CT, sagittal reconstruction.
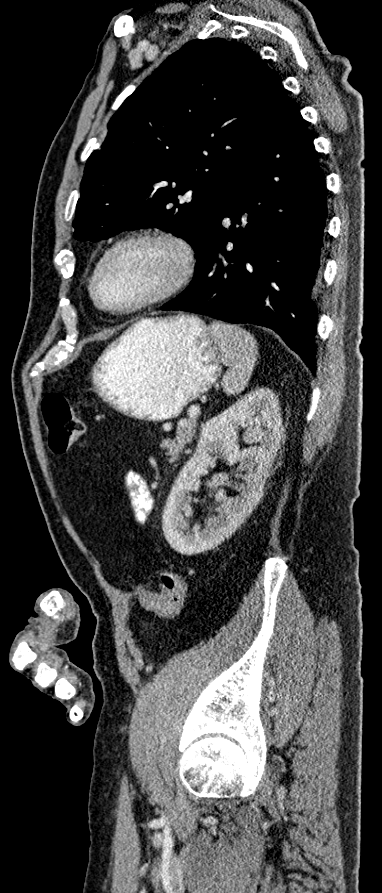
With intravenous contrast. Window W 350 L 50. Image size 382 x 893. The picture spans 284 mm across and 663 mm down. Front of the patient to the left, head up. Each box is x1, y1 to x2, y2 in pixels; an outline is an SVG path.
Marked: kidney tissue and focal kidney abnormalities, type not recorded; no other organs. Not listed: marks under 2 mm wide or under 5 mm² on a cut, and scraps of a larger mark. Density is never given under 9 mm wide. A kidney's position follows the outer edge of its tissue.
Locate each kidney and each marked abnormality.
Left kidney x1=160 y1=386 x2=286 y2=558.
No abnormality is recorded in the left kidney on this cut.